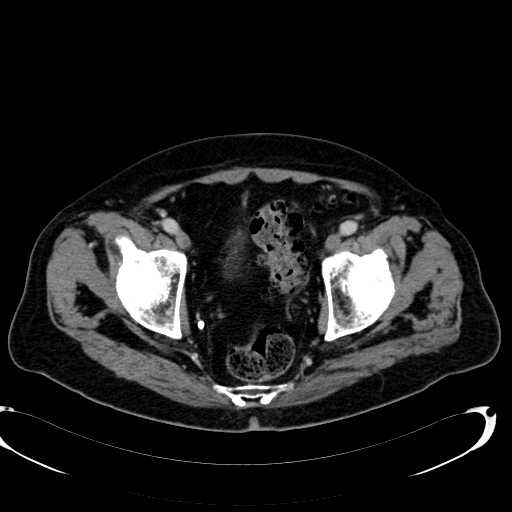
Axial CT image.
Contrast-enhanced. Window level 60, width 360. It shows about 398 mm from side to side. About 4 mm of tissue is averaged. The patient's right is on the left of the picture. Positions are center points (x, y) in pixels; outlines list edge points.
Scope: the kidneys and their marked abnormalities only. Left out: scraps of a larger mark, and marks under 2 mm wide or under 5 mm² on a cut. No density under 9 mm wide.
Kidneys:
The slice lies below the level of the kidneys, by roughly 16 cm; no kidney tissue is cut.